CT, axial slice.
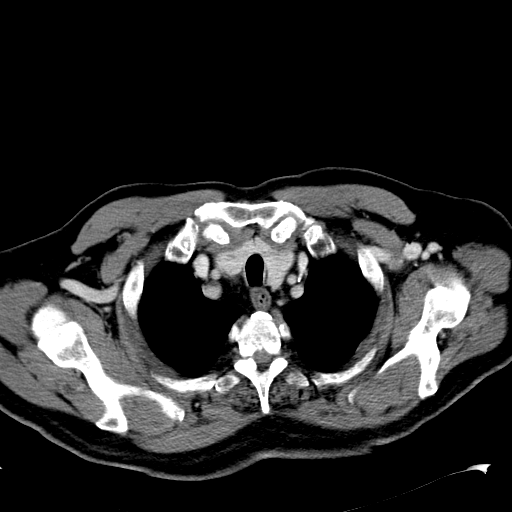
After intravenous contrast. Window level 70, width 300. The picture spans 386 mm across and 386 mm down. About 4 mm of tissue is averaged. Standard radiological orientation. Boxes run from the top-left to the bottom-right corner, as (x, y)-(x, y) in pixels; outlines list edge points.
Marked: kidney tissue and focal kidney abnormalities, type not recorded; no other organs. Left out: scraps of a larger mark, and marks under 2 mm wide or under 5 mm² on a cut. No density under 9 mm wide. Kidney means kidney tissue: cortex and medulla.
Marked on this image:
No kidney is on this slice, which lies roughly 29 cm above the level of the kidney.